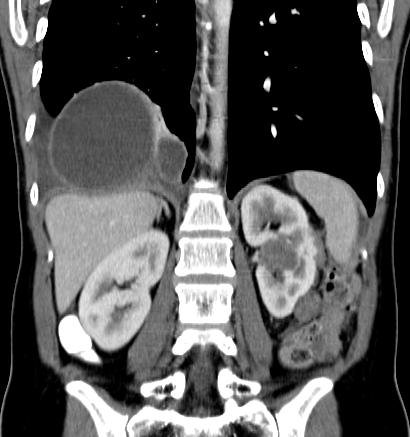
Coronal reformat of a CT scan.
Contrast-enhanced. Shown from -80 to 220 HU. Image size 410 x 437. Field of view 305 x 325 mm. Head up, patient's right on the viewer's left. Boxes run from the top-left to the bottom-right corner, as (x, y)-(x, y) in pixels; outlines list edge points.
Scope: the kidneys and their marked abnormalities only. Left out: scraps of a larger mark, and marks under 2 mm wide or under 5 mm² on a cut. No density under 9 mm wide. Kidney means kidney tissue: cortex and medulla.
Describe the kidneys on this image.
Right kidney tissue: outline (150, 231) (159, 231) (165, 234) (169, 240) (169, 248) (165, 260) (164, 271) (157, 282) (147, 290) (150, 298) (149, 312) (139, 329) (123, 346) (116, 350) (101, 348) (88, 334) (81, 322) (79, 314) (79, 301) (84, 285) (94, 270) (114, 250) (123, 247) (132, 239). Left kidney tissue: outline (265, 183) (298, 200) (304, 208) (305, 214) (308, 216) (308, 224) (312, 234) (316, 237) (316, 245) (318, 248) (318, 252) (315, 257) (313, 283) (301, 299) (295, 304) (289, 316) (283, 318) (273, 317) (266, 307) (258, 284) (258, 262) (263, 266) (272, 270) (275, 276) (279, 276) (282, 273) (281, 270) (283, 269) (294, 268) (297, 265) (298, 259) (297, 248) (298, 245) (302, 242) (302, 239) (299, 234) (281, 234) (279, 238) (273, 238) (268, 240) (266, 244) (260, 247) (253, 247) (248, 243) (243, 230) (241, 209) (242, 204) (244, 198) (254, 187).
The left kidney has a focal abnormality of 36 x 29 mm, at (258, 233)-(303, 271); about 55 HU inside, lower than the kidney tissue beside it (about 130 HU). The left kidney has a focal abnormality of 39 x 22 mm, outline (310, 290) (313, 290) (317, 293) (318, 300) (324, 302) (340, 302) (343, 304) (343, 308) (341, 310) (329, 310) (320, 313) (318, 315) (314, 315) (313, 316) (314, 316) (319, 318) (313, 318) (301, 325) (296, 324) (293, 322) (293, 319) (296, 318) (292, 316) (292, 313) (294, 308) (296, 306) (300, 305) (295, 303) (303, 302) (304, 302) (301, 300) (303, 297) (303, 295) (307, 294); attenuation near 50 HU, lower than the kidney tissue beside it (about 160 HU). 6 x 5 mm focal abnormality of the left kidney, at (312, 229)-(323, 238). The left kidney has a focal abnormality of 16 x 7 mm, at (314, 238)-(326, 262).
No focal abnormality is marked in the right kidney on this image.
Impression: four separate marked areas on this image; the largest, on the left, measures 39 x 22 mm.